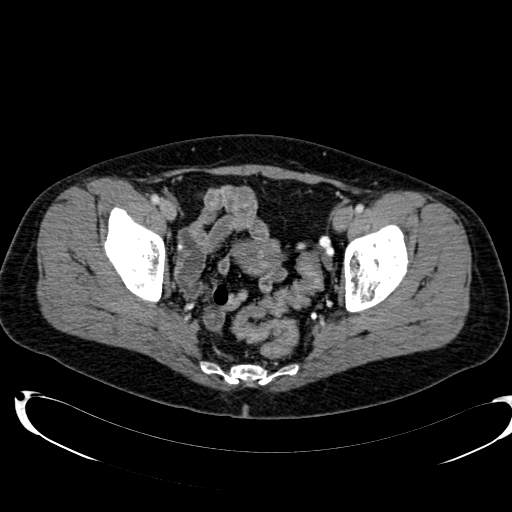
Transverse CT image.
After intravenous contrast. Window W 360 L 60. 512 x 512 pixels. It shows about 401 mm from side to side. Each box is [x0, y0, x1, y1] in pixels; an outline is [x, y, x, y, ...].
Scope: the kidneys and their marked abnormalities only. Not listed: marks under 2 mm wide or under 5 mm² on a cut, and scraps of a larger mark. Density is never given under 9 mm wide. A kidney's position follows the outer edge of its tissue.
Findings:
This slice is about 10 cm below the level of the kidneys and shows no kidney.